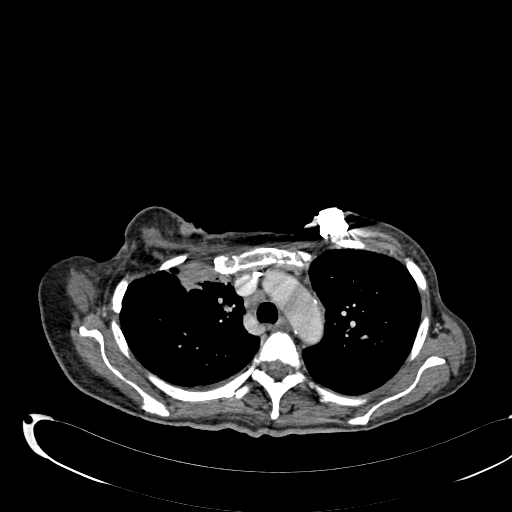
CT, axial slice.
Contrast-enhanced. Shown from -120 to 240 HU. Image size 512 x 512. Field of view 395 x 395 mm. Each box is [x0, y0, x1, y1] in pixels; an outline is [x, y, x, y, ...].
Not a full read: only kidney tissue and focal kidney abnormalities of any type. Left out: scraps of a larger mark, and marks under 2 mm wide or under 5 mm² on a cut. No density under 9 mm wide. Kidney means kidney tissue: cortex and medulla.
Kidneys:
No kidney is on this slice, which lies roughly 15 cm above the level of the kidneys.